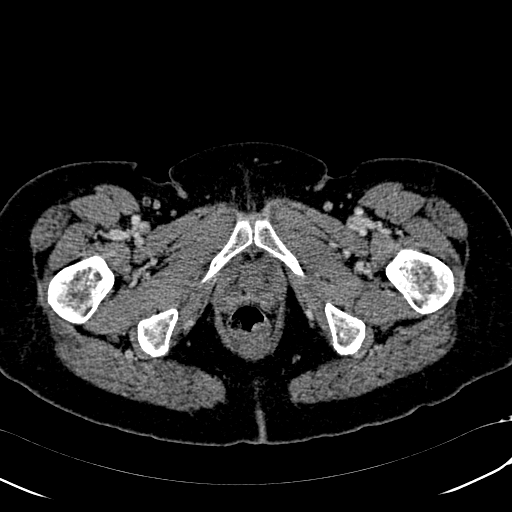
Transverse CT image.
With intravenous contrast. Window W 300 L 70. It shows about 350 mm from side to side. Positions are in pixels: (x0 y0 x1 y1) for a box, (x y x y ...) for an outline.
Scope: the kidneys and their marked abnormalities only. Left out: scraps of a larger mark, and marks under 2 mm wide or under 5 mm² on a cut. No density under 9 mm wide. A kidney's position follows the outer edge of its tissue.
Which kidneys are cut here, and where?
No kidney is on this slice, which lies roughly 19 cm below the level of the kidneys.
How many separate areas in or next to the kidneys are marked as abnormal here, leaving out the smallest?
None.